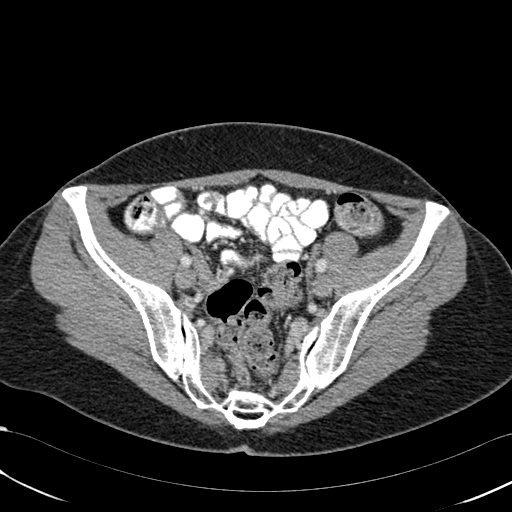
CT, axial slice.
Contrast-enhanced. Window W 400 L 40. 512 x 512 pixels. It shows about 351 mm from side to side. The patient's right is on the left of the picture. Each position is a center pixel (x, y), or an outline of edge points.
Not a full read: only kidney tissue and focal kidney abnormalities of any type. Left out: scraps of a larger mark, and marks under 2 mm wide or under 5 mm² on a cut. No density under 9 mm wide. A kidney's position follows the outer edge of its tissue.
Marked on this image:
No kidney is on this slice, which lies roughly 10 cm below the level of the kidneys.